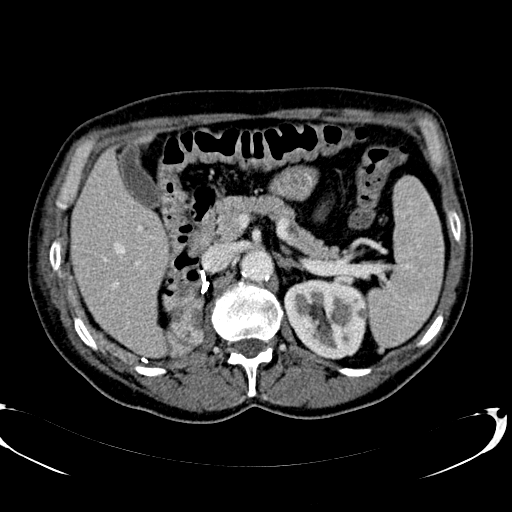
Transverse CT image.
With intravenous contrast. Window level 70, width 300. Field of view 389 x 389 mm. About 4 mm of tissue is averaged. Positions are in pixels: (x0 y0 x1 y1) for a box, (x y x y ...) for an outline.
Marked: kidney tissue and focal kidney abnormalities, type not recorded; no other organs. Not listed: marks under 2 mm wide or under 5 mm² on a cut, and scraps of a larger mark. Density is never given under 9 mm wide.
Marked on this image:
There is no right kidney. Left kidney (282 278 368 361).
7 x 6 mm focal lesion of the left kidney, lateral part, at (357 308 366 319).